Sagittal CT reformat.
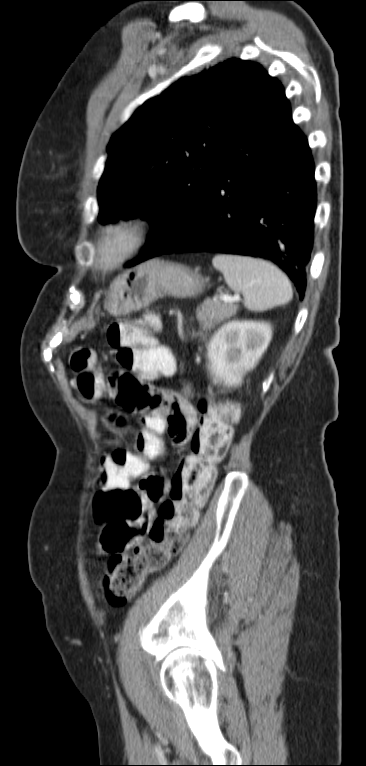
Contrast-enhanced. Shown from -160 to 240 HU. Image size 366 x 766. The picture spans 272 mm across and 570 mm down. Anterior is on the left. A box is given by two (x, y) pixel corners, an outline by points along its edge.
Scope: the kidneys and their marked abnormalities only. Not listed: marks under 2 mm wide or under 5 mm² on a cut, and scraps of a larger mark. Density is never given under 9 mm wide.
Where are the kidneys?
Left kidney tissue: outline (235, 320) (270, 323) (273, 325) (273, 334) (262, 357) (253, 366) (252, 369) (241, 379) (239, 385) (237, 387) (221, 387) (213, 380) (210, 373) (210, 351) (208, 346) (211, 343) (214, 334) (223, 325).
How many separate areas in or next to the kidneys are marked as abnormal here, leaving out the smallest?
None.
The left kidney shows no marked focal abnormality here.